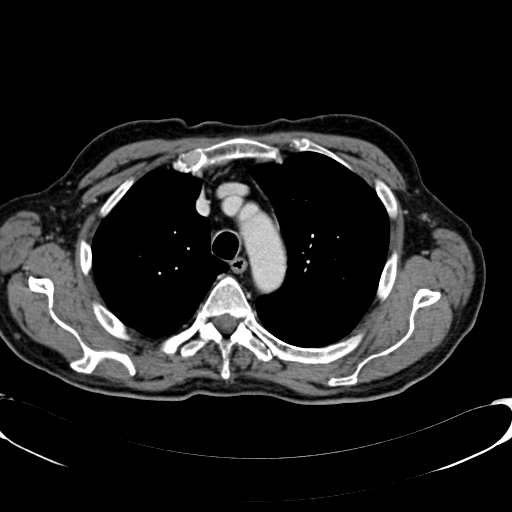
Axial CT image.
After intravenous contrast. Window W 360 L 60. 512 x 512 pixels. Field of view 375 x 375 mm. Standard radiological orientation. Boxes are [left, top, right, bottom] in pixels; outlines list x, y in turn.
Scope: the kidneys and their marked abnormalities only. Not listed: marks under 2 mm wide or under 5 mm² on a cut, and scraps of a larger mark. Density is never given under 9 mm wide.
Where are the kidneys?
The slice lies above the level of the kidneys, by roughly 21 cm; no kidney tissue is cut.
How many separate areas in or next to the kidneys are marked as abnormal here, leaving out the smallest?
None.